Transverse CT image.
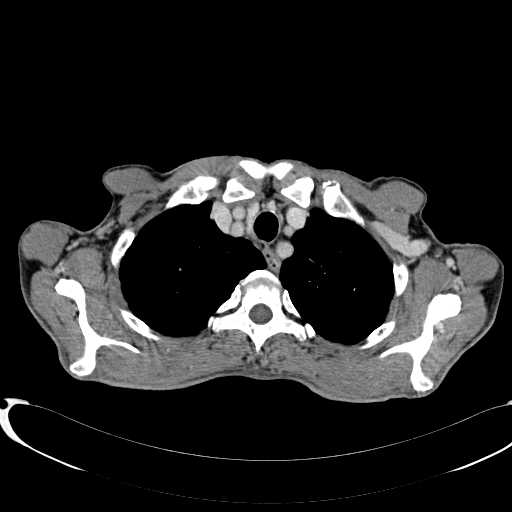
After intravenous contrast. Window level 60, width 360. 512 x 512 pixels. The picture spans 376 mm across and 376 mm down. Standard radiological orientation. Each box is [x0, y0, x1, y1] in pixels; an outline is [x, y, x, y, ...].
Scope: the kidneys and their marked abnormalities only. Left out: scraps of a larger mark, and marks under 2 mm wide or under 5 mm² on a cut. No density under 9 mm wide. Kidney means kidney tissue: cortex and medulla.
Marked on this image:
No kidney is on this slice, which lies about 23 cm above the level of the kidneys.